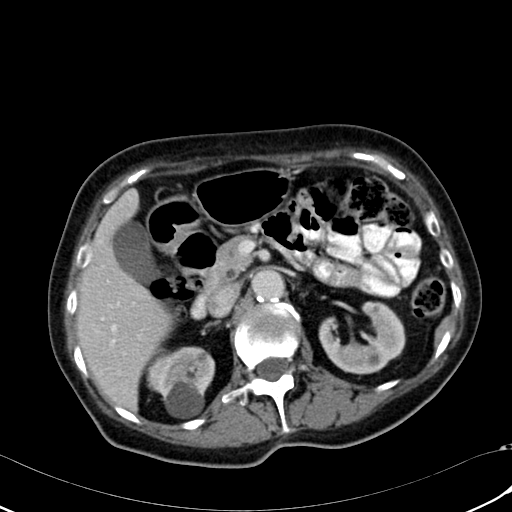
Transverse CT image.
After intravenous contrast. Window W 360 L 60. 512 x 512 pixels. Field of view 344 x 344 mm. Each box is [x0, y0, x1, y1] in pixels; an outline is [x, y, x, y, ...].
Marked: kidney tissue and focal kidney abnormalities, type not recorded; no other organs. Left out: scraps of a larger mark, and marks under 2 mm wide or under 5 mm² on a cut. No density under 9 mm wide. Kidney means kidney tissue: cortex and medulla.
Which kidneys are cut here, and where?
Right kidney tissue: outline [184, 348, 198, 348, 202, 350, 203, 353, 198, 358, 200, 361, 204, 360, 205, 356, 209, 355, 215, 365, 214, 377, 207, 386, 204, 392, 204, 396, 201, 396, 198, 393, 198, 391, 189, 383, 179, 381, 173, 386, 173, 388, 166, 398, 161, 393, 153, 389, 149, 382, 151, 365, 158, 355, 174, 353], cut through its upper pole. The left renal parenchyma is at [317, 300, 407, 376].
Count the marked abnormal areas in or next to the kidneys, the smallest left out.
Four.
The right kidney has a focal abnormality of 28 x 26 mm, posterior part, at [163, 380, 206, 419]; about 10 HU inside, close to water in density, hypodense to the adjacent parenchyma (95 HU).
The right kidney has a focal abnormality of 7 x 4 mm, anteromedial part, at [197, 351, 208, 362].
Focal abnormality of the left kidney, posterior part, 8 x 6 mm, at [367, 353, 380, 365].
Left renal focal abnormality, at [373, 306, 379, 313]; under 5 mm on this cut.